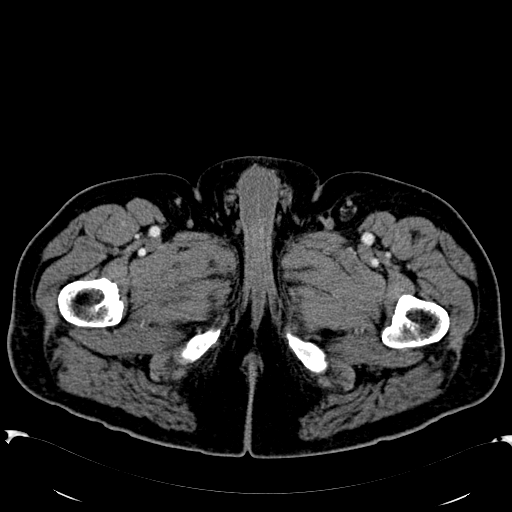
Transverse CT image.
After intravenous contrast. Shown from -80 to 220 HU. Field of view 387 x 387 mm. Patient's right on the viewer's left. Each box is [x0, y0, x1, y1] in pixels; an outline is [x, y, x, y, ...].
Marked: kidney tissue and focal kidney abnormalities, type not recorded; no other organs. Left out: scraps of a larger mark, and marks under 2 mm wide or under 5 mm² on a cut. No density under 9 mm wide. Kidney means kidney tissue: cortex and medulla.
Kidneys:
This slice is roughly 25 cm below the level of the kidneys and shows no kidney.